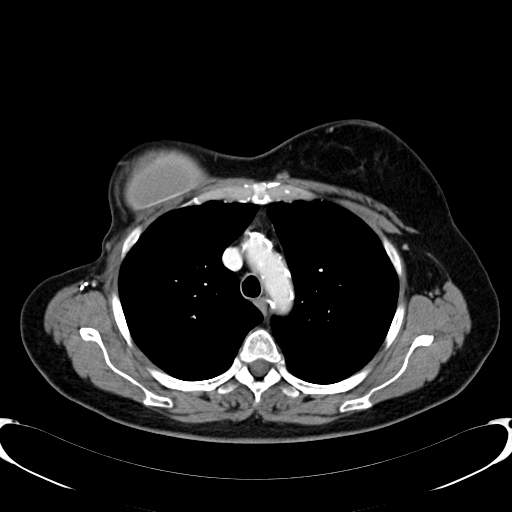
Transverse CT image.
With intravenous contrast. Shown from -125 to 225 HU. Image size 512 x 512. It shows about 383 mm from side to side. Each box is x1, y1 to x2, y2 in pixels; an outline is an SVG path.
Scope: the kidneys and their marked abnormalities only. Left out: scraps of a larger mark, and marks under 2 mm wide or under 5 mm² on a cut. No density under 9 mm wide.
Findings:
The slice lies above the level of the kidneys, by roughly 20 cm; no kidney tissue is cut.